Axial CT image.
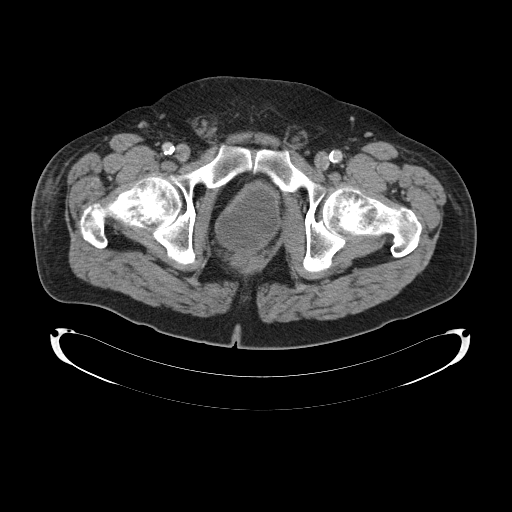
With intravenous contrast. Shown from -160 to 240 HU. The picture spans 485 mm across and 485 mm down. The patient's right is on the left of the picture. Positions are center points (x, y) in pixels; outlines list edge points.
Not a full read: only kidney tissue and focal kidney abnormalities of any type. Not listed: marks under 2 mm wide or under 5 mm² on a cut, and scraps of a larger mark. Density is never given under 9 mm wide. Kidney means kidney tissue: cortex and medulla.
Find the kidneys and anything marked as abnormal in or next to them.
The slice lies below the level of the kidneys, by about 17 cm; no kidney tissue is cut.